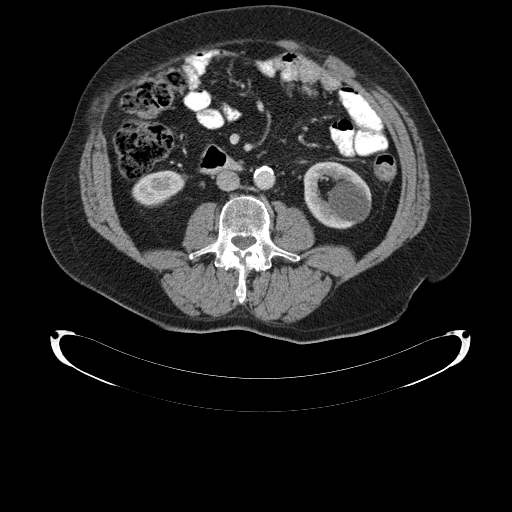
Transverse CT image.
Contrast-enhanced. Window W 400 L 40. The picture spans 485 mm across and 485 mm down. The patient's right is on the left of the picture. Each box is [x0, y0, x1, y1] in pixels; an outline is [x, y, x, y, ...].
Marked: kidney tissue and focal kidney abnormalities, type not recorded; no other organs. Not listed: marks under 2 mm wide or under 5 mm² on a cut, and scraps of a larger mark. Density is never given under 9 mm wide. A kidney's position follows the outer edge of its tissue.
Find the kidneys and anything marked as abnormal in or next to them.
Right kidney tissue: [131, 168, 187, 208], cut through its lower pole. Left kidney tissue: outline [322, 162, 339, 163, 353, 170, 362, 178, 371, 191, 372, 203, 369, 202, 369, 198, 366, 192, 359, 184, 348, 182, 341, 183, 336, 178, 330, 176, 323, 177, 318, 184, 318, 191, 322, 201, 329, 203, 333, 211, 344, 221, 350, 223, 356, 222, 357, 225, 346, 229, 329, 227, 321, 223, 309, 210, 305, 201, 305, 174, 310, 167].
- The right kidney has a focal abnormality of 0.7 x 0.5 cm, medial part, at [180, 174, 189, 182].
- 4.4 x 3.8 cm focal abnormality of the left kidney, lateral part, outline [342, 182, 360, 184, 364, 188, 369, 197, 369, 201, 371, 203, 370, 213, 365, 220, 359, 223, 349, 223, 343, 221, 330, 208, 327, 193, 337, 184]; mean about 10 HU, near water density.